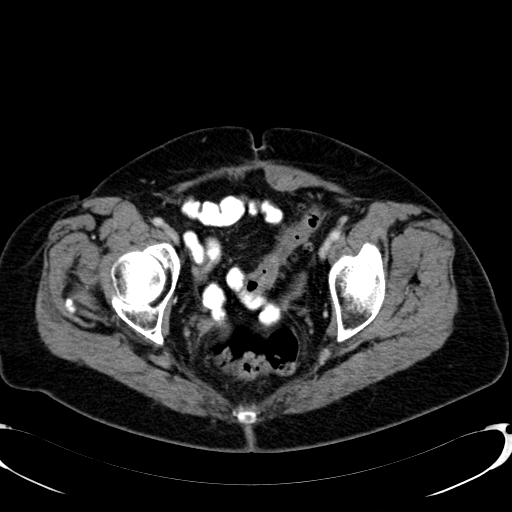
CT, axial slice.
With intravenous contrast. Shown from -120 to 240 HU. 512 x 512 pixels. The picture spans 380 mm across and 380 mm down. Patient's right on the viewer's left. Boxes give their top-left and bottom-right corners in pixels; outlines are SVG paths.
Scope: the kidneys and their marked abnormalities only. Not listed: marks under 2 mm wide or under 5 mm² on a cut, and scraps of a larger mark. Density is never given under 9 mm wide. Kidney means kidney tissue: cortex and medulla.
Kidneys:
The slice lies below the level of the kidneys, by about 14 cm; no kidney tissue is cut.